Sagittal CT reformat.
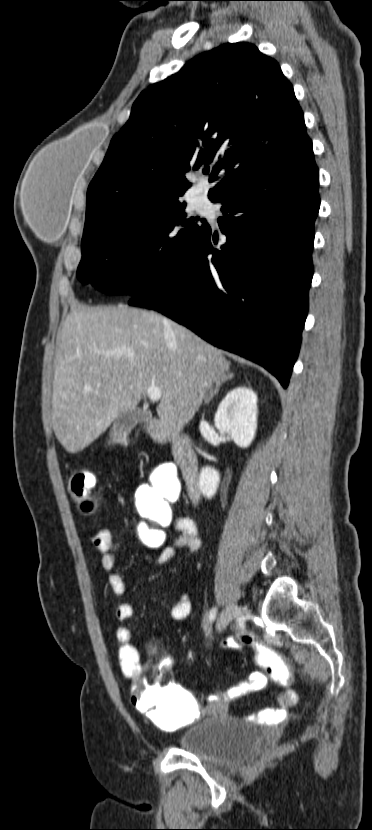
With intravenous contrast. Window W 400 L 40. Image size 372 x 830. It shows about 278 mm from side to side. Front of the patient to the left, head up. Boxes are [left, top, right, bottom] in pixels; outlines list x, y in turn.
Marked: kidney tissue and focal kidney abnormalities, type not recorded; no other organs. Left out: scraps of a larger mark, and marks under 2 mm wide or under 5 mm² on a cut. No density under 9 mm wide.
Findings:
Right kidney tissue: in two parts, outline [204, 467, 212, 467, 215, 469, 219, 473, 219, 476, 221, 478, 221, 481, 217, 486, 217, 489, 214, 492, 214, 495, 212, 497, 204, 497, 201, 495, 201, 493, 198, 489, 198, 474] and outline [237, 387, 250, 387, 253, 389, 258, 399, 258, 429, 249, 447, 238, 447, 226, 433, 216, 427, 213, 418, 225, 395].
No focal abnormality is marked in the right kidney on this image.